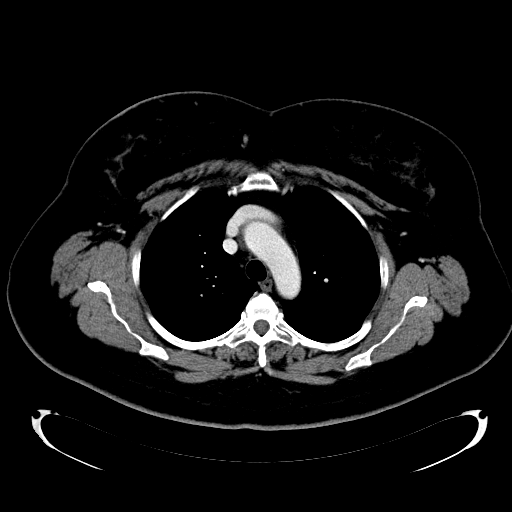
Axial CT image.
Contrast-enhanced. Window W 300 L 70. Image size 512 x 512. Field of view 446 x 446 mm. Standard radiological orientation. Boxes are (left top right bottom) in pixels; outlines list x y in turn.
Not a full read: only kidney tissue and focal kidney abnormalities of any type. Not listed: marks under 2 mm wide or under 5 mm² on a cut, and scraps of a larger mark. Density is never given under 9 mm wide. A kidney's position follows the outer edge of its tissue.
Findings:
No kidney is on this slice, which lies roughly 20 cm above the level of the kidneys.